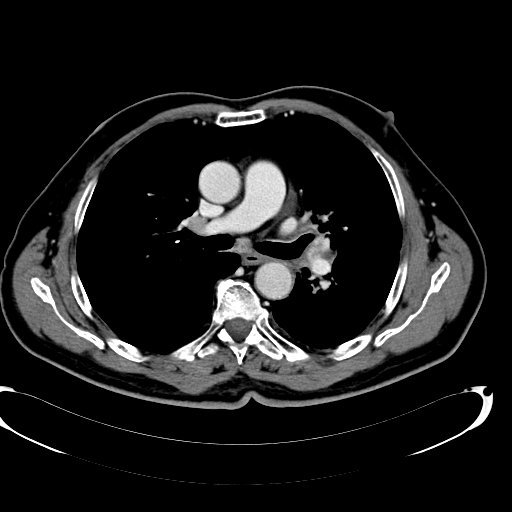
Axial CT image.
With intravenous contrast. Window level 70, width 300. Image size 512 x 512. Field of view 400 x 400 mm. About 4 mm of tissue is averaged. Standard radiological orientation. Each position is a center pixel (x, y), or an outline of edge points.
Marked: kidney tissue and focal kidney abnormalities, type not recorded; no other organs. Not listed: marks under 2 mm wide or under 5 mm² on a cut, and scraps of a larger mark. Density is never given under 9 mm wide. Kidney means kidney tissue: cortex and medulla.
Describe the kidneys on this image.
No kidney is on this slice, which lies roughly 18 cm above the level of the kidney.